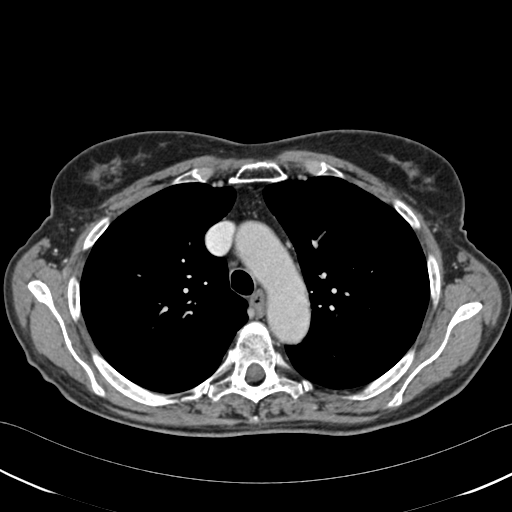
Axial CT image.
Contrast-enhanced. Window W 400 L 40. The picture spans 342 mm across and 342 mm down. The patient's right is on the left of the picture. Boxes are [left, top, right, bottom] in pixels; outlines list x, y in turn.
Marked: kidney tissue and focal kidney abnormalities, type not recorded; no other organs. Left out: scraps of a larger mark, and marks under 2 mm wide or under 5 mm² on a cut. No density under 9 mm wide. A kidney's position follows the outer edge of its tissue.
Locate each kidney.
This slice is about 19 cm above the level of the kidneys and shows no kidney.
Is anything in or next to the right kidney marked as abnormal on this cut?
No.
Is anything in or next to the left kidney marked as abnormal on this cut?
No.